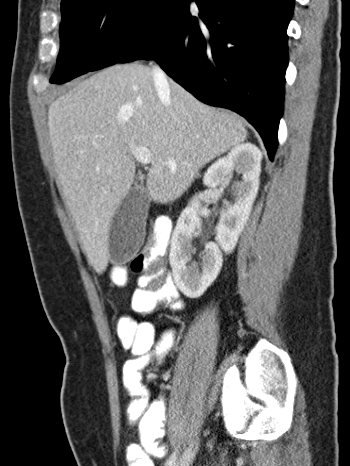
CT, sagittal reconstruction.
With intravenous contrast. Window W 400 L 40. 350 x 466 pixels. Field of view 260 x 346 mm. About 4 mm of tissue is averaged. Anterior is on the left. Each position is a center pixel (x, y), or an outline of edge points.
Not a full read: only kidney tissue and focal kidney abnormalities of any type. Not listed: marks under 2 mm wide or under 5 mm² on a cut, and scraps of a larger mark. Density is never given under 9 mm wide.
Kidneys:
Right kidney tissue: outline (243, 144) (251, 144) (255, 146) (260, 151) (261, 154) (261, 168) (260, 175) (258, 178) (259, 186) (256, 196) (252, 202) (250, 216) (240, 232) (235, 247) (230, 252) (225, 252) (223, 254) (222, 266) (216, 279) (208, 286) (200, 296) (187, 296) (180, 289) (177, 282) (174, 279) (173, 269) (170, 264) (171, 240) (173, 232) (180, 218) (180, 214) (186, 208) (191, 200) (201, 194) (200, 205) (195, 212) (195, 215) (198, 218) (198, 225) (188, 242) (187, 248) (200, 263) (200, 271) (201, 272) (202, 261) (206, 246) (210, 241) (214, 242) (216, 240) (217, 229) (223, 213) (228, 206) (234, 203) (237, 196) (235, 192) (235, 184) (241, 179) (243, 176) (235, 170) (234, 170) (228, 181) (228, 184) (224, 186) (221, 195) (210, 198) (205, 197) (205, 176) (207, 171) (216, 161) (226, 156) (236, 147).
The right kidney shows no marked focal lesion here.